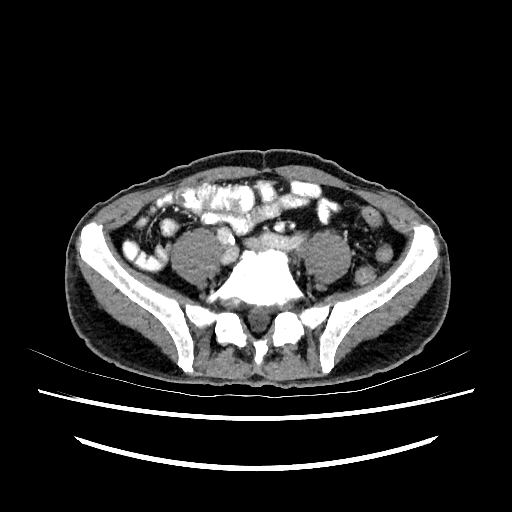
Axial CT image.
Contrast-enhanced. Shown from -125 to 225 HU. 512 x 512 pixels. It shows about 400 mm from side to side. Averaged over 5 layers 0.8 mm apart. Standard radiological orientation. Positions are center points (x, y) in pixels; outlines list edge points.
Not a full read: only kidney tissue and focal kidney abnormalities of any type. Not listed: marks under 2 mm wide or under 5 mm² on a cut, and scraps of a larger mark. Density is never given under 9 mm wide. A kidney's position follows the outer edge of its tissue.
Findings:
No kidney is on this slice, which lies about 6 cm below the level of the kidneys.